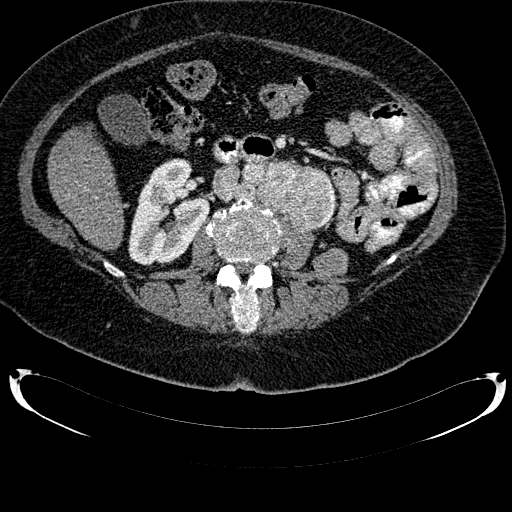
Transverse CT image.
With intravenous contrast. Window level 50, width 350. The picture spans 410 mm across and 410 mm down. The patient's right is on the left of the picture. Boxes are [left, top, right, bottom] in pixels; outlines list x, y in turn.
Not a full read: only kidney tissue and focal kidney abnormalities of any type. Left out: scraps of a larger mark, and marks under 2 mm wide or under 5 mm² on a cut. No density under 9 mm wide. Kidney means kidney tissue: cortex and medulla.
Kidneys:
The right renal parenchyma is at [128, 158, 210, 266]. There is no left kidney.
The right kidney has a focal abnormality of 6 by 6 mm, anterior part, at [151, 183, 161, 193].